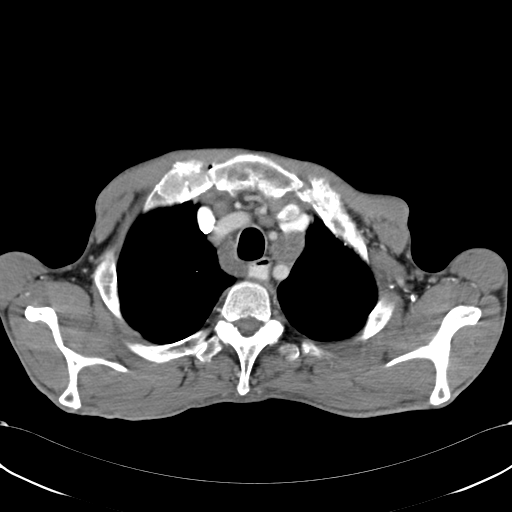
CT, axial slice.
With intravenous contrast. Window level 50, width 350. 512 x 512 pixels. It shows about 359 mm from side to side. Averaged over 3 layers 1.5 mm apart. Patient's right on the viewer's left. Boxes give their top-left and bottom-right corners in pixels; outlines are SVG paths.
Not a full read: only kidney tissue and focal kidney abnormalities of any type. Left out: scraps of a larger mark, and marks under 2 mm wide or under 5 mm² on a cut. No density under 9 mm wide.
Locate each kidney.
No kidney is on this slice, which lies about 28 cm above the level of the kidney.
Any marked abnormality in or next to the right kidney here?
No.
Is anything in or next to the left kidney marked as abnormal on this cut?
No.